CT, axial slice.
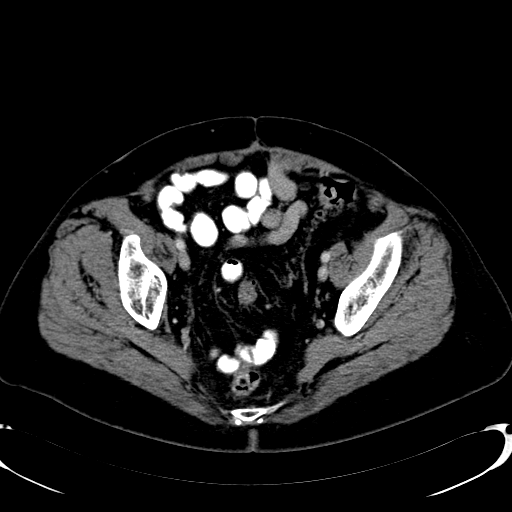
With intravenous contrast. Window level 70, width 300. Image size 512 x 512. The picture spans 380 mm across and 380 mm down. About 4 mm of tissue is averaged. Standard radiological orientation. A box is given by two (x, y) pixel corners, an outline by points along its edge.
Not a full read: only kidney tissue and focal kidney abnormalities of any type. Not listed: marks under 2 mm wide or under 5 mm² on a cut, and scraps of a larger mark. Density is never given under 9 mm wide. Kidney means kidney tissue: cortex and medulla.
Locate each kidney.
The slice lies below the level of the kidneys, by roughly 11 cm; no kidney tissue is cut.
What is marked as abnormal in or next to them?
None.